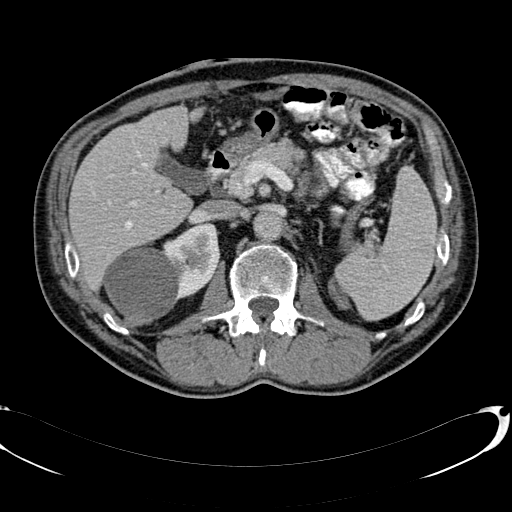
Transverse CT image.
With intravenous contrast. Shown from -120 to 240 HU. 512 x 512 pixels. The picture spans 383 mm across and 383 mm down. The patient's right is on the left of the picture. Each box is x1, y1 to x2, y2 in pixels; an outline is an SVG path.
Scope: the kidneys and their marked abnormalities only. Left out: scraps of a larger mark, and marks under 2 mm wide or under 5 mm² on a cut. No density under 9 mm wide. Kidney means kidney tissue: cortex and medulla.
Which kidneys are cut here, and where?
Right kidney tissue: outline M198 225H213L217 230L219 247V262L217 269L211 276L209 282H207L206 285L203 286L201 289L196 290L194 293L175 299L177 290L179 288L178 281L179 274L181 272L168 260L162 249L170 239L178 237L184 231L192 229L193 227Z, at the level of its upper pole. The left kidney is not seen on this cut.
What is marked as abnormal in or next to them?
5.9 x 5.6 cm abnormality of the right kidney, lateral part, outline M143 244L149 249L163 251L168 259L179 268V270L181 271L179 275L178 282L179 289L177 291V295L173 304L161 316L154 318H130L123 313H120L112 304L106 292V289L102 284V279L107 267L124 251L134 246Z; mean about 35 HU, darker than the nearby kidney tissue (about 140 HU).